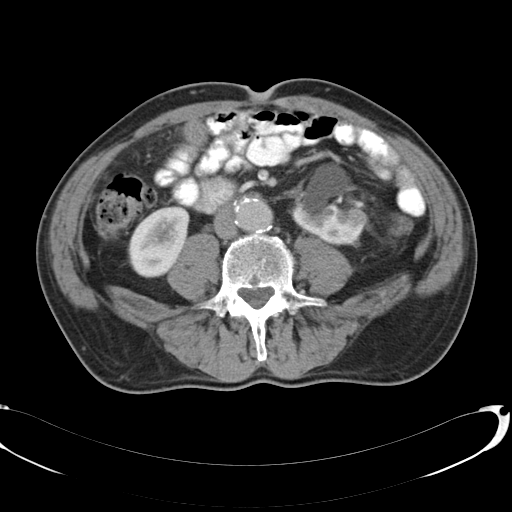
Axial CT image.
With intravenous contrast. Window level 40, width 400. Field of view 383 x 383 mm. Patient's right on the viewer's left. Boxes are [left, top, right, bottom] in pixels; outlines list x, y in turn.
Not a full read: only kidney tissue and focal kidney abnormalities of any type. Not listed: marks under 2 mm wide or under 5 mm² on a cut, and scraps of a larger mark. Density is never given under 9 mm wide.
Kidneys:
Right kidney [128, 205, 190, 279], at the level of its lower pole. The left renal parenchyma is at [291, 203, 368, 245], cut through its interpolar region.
No focal lesion is recorded in the left kidney on this cut.